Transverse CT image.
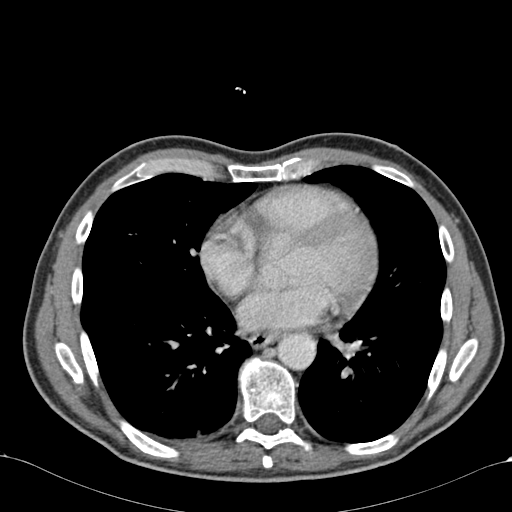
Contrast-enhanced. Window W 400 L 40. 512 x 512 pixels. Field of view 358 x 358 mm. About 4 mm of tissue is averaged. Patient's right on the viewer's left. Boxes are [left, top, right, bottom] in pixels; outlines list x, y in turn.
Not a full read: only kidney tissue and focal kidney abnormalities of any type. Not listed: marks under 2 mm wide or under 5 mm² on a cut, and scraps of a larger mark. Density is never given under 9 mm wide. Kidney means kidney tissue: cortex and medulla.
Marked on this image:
This slice is roughly 11 cm above the level of the kidney and shows no kidney.